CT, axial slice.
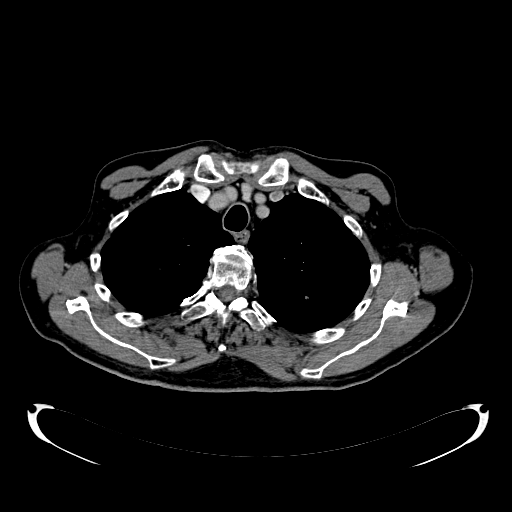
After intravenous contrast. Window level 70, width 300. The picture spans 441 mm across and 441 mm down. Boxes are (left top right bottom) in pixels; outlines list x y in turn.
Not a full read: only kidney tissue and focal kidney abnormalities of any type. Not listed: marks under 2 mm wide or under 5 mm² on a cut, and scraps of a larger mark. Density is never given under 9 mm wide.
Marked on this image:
The slice lies above the level of the kidneys, by roughly 22 cm; no kidney tissue is cut.